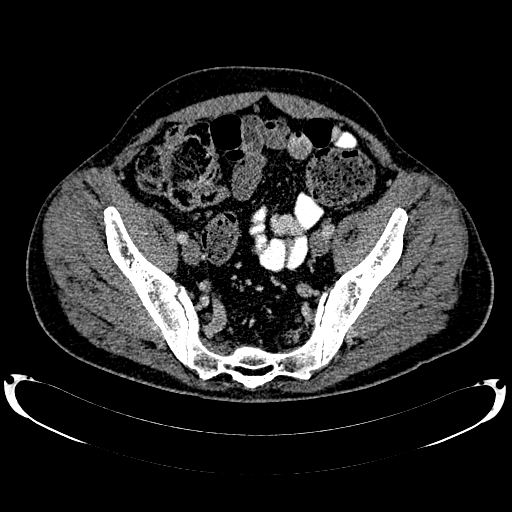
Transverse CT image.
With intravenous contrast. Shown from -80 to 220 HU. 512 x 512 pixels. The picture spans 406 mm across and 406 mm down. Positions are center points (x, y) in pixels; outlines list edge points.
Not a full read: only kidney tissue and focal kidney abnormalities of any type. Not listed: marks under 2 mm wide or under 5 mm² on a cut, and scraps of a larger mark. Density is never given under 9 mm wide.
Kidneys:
This slice is roughly 12 cm below the level of the kidneys and shows no kidney.